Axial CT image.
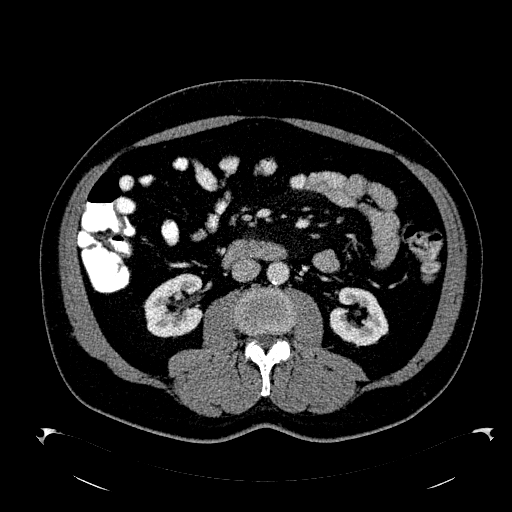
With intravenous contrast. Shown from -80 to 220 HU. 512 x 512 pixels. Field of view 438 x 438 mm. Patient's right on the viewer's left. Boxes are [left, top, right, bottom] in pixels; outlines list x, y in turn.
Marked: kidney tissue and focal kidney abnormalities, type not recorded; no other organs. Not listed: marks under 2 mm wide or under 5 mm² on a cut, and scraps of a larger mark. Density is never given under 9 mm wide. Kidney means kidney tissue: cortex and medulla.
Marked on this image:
Right kidney [142, 272, 204, 338], at the level of its middle third. The left renal parenchyma is at [328, 286, 390, 347].
No focal abnormality is recorded in the right kidney on this cut.